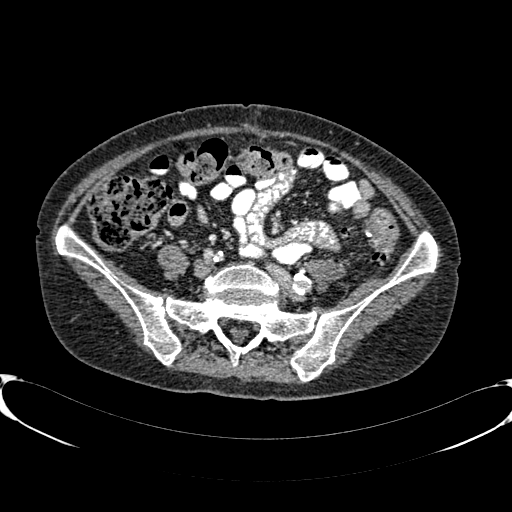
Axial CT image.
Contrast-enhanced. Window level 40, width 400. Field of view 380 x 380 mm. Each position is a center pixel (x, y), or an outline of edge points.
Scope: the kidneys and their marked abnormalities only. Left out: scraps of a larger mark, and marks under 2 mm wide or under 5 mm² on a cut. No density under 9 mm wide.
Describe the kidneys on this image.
The slice lies below the level of the kidney, by less than 3 cm; no kidney tissue is cut.